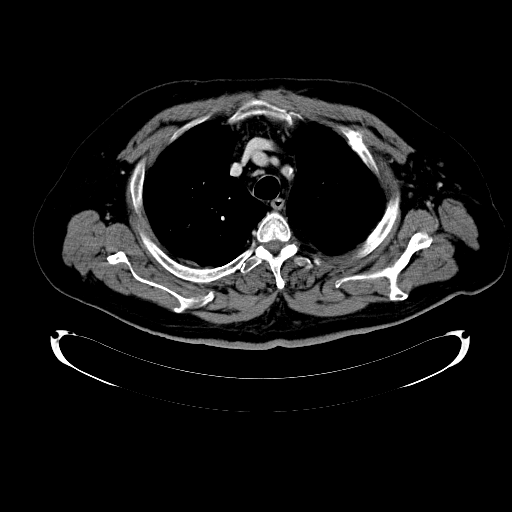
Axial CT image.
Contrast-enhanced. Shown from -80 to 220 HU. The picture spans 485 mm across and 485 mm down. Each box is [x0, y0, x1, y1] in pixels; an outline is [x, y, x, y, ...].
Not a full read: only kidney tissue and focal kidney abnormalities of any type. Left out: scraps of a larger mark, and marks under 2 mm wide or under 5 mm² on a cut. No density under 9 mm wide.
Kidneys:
No kidney is on this slice, which lies about 22 cm above the level of the kidneys.